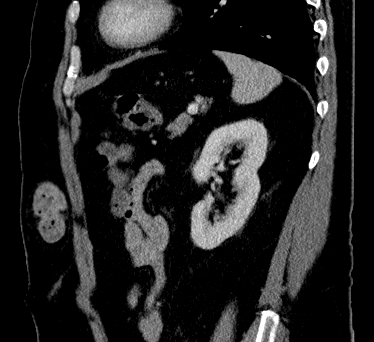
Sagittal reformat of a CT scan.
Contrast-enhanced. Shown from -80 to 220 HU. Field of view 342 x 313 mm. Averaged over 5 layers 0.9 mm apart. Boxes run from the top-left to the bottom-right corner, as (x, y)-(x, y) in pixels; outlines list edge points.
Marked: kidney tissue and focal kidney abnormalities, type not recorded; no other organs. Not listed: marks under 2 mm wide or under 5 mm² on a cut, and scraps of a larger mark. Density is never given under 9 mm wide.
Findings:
Left kidney (189, 116)-(269, 252).
No focal abnormality is marked in the left kidney on this image.